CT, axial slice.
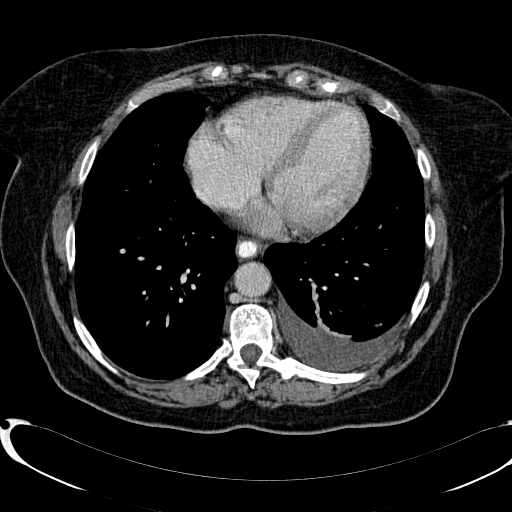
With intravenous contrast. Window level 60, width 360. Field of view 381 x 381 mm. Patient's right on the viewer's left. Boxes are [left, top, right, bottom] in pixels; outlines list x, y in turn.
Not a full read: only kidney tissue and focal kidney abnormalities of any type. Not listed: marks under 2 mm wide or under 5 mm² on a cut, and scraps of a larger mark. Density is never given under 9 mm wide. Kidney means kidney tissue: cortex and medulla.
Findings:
This slice is about 7 cm above the level of the kidneys and shows no kidney.